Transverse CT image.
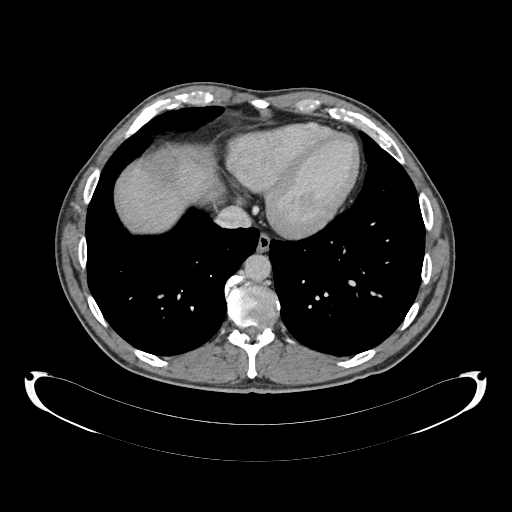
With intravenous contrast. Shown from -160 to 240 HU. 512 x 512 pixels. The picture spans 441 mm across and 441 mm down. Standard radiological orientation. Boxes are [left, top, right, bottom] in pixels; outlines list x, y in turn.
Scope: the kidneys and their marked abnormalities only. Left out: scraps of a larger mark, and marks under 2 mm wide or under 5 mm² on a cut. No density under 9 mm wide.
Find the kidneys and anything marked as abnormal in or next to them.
No kidney is on this slice, which lies roughly 7 cm above the level of the kidneys.